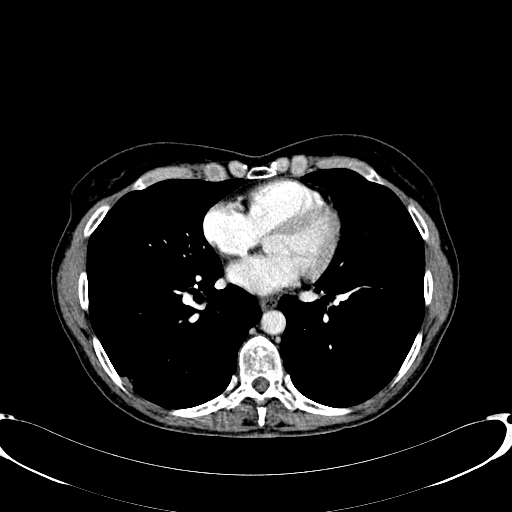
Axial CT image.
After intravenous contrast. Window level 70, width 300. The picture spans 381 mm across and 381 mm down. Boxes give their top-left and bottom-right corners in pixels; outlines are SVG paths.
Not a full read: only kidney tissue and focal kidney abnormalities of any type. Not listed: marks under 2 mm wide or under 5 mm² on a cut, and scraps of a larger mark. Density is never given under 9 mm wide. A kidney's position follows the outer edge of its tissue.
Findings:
No kidney is on this slice, which lies about 10 cm above the level of the kidneys.